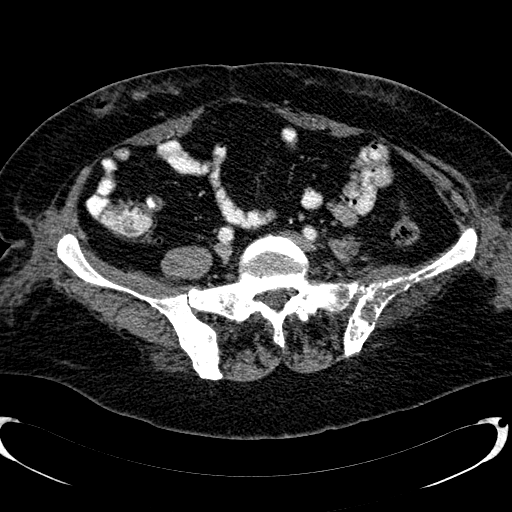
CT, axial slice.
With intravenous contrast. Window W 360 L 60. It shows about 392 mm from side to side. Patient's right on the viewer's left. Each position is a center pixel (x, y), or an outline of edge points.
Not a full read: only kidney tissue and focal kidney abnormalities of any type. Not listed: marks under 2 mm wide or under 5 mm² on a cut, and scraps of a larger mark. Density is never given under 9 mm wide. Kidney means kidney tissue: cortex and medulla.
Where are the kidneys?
This slice is about 7 cm below the level of the kidneys and shows no kidney.
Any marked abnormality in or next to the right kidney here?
No.
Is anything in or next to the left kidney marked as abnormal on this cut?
No.